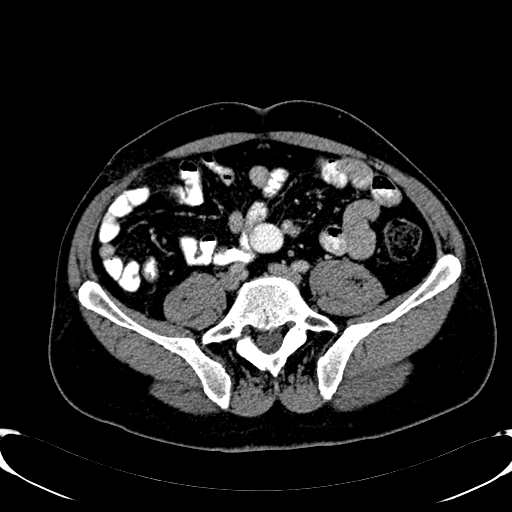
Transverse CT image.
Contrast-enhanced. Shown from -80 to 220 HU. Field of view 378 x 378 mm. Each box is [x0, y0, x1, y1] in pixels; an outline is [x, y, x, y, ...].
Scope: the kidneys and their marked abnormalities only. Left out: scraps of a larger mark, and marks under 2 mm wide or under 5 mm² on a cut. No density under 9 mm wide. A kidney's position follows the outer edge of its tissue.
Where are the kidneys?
This slice is about 3 cm below the level of the kidney and shows no kidney.
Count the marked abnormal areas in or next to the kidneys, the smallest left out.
None.